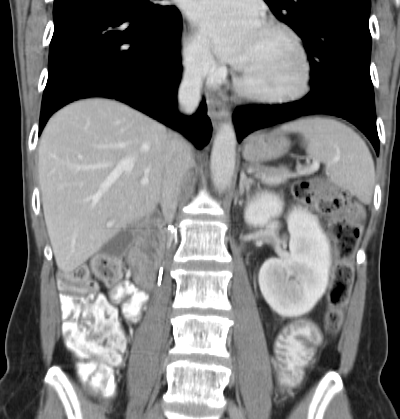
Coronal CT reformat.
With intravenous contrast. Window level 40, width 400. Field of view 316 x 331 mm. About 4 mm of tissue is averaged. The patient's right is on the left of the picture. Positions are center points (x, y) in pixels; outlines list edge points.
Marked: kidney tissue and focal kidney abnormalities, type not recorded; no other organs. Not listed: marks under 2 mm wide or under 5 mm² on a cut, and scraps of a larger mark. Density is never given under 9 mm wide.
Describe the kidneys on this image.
No right kidney on this image. Left kidney tissue: in two parts, outline (259, 193) (272, 193) (277, 195) (282, 201) (281, 202) (282, 209) (279, 215) (265, 225) (253, 227) (249, 224) (246, 219) (245, 212) (248, 205) (252, 201) (252, 199) (256, 197) (257, 194) and outline (292, 210) (300, 210) (309, 213) (319, 224) (330, 243) (331, 257) (329, 276) (323, 295) (319, 298) (310, 311) (299, 317) (288, 317) (280, 315) (274, 311) (272, 306) (262, 294) (259, 285) (260, 268) (269, 258) (280, 258) (290, 256) (290, 236) (287, 216).
No focal abnormality is recorded in the left kidney on this cut.